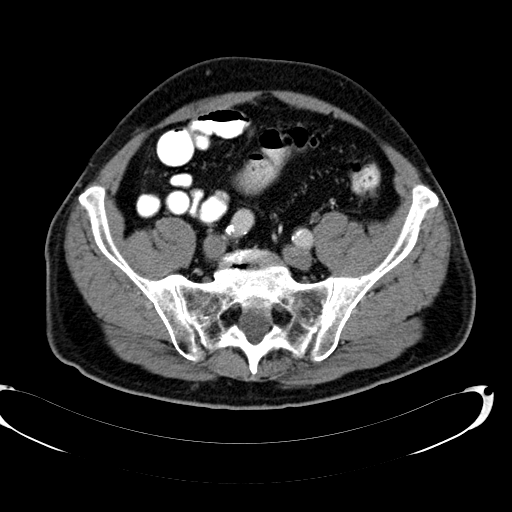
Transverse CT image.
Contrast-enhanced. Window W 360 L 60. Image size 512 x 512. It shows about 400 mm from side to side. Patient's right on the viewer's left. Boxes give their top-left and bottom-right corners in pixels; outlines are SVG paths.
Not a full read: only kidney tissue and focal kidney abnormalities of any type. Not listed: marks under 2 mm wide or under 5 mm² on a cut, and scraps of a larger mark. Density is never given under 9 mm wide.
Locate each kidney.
This slice is roughly 8 cm below the level of the kidney and shows no kidney.
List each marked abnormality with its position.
None.